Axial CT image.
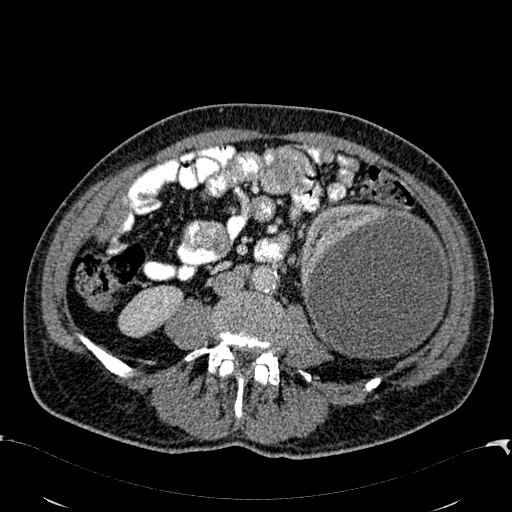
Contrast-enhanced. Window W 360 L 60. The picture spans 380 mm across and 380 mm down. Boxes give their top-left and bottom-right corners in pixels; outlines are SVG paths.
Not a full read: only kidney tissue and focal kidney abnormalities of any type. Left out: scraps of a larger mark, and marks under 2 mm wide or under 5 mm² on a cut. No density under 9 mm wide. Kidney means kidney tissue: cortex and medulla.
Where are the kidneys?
Right kidney tissue: x1=116 y1=285 x2=185 y2=338, cut through its lower pole. Left kidney tissue: outline M345 206H376L389 208L396 212L382 215L373 221L352 229L342 237L334 241L325 250L308 274L307 278L306 287L310 309L309 316L300 287V273L304 262L307 236L317 218L324 211L332 208Z.
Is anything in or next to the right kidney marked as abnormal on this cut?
No. No focal abnormality is recorded in the right kidney on this cut.
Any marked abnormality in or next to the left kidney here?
Yes. Focal abnormality of the left kidney, 116 x 101 mm, outline M389 213H404L408 216L417 218L420 221L427 224L439 238L445 253V261L447 267L446 308L438 326L431 336L423 344L412 350L382 358H361L344 355L334 351L324 343L314 329L310 317V310L307 298L306 282L308 273L325 249L333 241L341 237L351 229L372 221L381 215Z; attenuation near 20 HU, near water density.